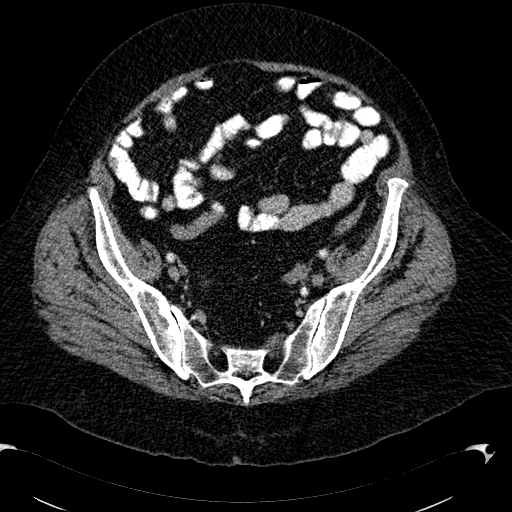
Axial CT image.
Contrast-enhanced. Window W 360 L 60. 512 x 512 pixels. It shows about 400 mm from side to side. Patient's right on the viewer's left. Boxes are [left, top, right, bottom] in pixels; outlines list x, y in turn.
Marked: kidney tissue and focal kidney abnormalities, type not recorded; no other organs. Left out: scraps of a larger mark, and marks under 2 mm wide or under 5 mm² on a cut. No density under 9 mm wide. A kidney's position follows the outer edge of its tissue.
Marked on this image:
No kidney is on this slice, which lies about 10 cm below the level of the kidneys.